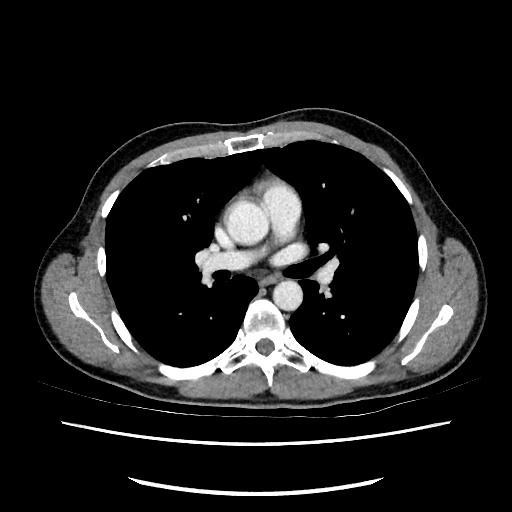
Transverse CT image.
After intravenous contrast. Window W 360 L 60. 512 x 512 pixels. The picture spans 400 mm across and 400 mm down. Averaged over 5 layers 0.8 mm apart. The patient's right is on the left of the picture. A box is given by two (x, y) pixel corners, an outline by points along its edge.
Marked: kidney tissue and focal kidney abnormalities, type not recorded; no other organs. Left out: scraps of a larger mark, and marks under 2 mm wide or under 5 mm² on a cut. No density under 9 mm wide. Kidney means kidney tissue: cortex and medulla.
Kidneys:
No kidney is on this slice, which lies roughly 16 cm above the level of the kidneys.